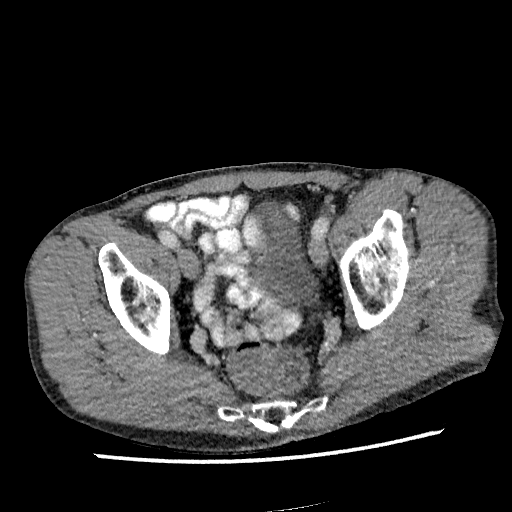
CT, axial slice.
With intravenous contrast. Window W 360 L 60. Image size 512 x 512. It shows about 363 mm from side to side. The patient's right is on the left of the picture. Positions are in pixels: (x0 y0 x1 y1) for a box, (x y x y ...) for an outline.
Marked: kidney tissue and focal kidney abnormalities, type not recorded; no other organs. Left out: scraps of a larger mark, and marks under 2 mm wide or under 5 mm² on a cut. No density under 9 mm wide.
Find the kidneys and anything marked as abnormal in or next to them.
The slice lies below the level of the kidneys, by about 11 cm; no kidney tissue is cut.